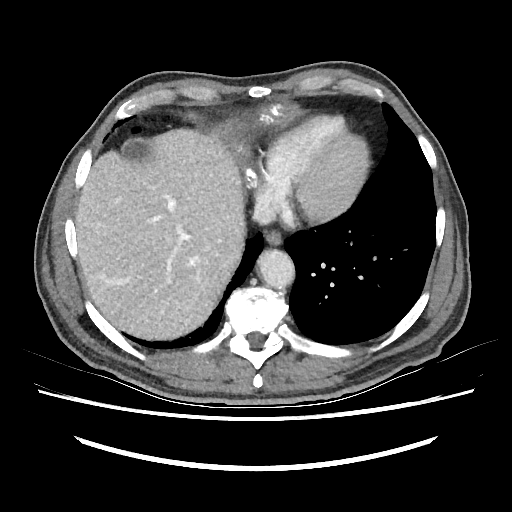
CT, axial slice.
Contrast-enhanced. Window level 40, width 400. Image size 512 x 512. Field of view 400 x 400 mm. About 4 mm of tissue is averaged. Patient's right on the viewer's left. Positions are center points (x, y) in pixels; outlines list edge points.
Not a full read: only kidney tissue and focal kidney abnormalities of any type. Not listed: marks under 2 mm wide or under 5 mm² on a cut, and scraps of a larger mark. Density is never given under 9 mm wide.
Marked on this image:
No kidney is on this slice, which lies about 5 cm above the level of the kidneys.